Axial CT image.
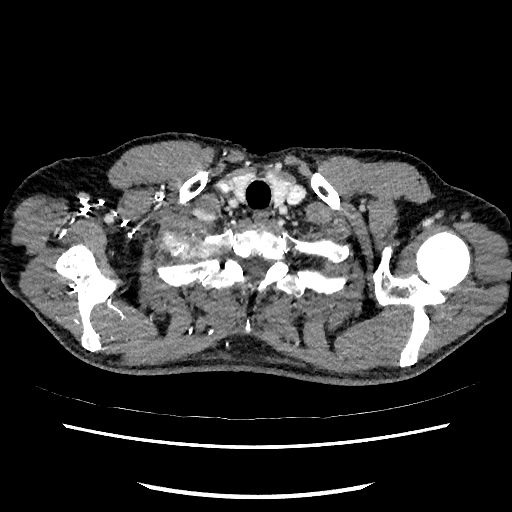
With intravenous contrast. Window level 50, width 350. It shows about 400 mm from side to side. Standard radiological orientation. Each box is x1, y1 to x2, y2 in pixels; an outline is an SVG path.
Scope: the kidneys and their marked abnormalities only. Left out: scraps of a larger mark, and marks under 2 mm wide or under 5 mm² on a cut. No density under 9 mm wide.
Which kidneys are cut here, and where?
This slice is about 24 cm above the level of the kidneys and shows no kidney.
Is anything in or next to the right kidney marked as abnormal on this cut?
No.
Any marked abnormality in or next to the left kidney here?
No.